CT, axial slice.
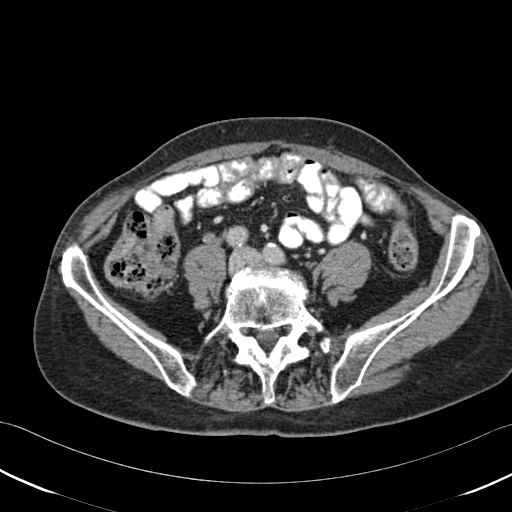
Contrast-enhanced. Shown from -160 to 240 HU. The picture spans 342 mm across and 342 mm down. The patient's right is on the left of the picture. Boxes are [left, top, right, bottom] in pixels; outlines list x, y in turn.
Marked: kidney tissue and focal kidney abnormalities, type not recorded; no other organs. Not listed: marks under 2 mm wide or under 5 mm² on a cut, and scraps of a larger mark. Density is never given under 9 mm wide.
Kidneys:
This slice is about 3 cm below the level of the kidneys and shows no kidney.